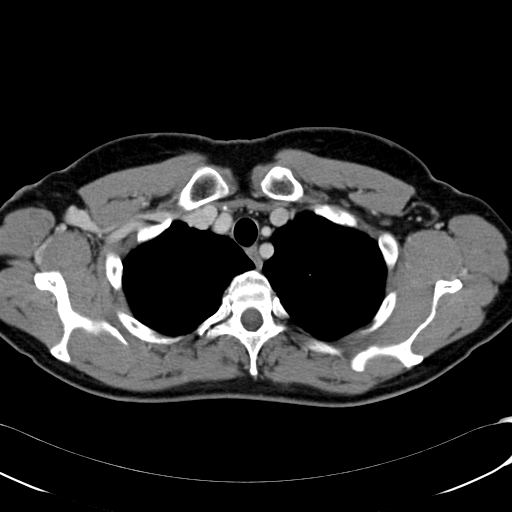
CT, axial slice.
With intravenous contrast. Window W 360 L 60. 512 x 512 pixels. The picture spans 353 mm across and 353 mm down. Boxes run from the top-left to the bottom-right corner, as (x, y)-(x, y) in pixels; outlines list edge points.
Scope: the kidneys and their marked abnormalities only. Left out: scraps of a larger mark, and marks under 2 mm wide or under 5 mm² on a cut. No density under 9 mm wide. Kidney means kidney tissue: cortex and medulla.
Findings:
This slice is about 23 cm above the level of the kidneys and shows no kidney.